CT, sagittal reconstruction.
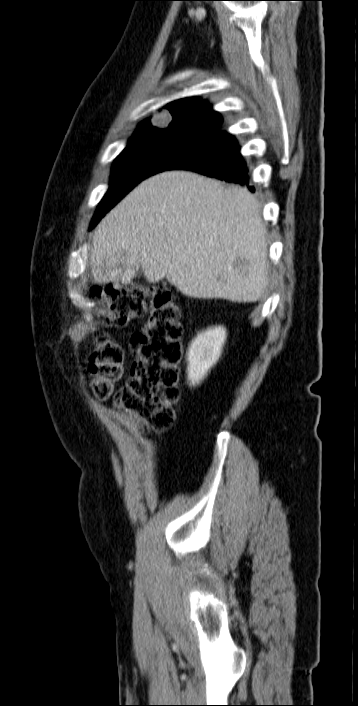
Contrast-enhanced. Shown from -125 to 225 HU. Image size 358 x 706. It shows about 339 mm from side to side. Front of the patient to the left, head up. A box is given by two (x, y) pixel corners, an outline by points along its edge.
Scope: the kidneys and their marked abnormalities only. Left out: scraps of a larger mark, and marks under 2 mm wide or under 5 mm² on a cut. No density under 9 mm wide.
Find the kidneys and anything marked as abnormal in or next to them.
Right kidney tissue: outline (214, 327) (223, 328) (226, 334) (220, 356) (208, 370) (204, 377) (200, 381) (192, 384) (188, 377) (189, 347) (196, 336) (202, 334) (209, 328).
No lesion is recorded in the right kidney on this cut.